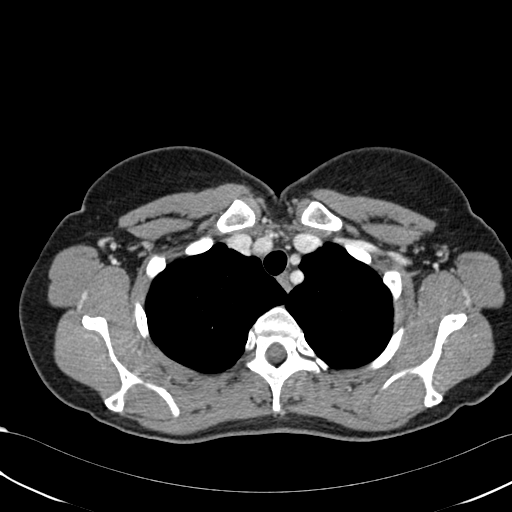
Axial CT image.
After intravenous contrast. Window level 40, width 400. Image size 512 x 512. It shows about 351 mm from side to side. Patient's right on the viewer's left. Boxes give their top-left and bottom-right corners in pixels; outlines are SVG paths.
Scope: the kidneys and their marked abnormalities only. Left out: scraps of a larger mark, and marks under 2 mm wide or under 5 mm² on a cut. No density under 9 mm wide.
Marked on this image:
This slice is roughly 20 cm above the level of the kidneys and shows no kidney.